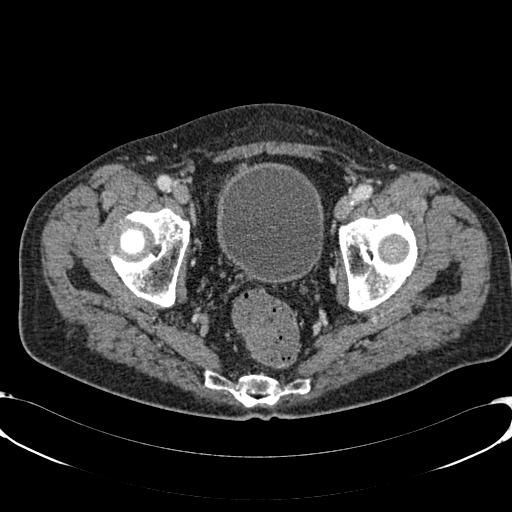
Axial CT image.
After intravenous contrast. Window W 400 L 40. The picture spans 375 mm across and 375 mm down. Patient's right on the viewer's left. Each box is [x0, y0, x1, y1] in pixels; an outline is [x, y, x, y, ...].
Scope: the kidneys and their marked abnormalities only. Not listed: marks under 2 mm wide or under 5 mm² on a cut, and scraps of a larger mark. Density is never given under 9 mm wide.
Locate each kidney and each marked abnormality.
This slice is about 15 cm below the level of the kidneys and shows no kidney.